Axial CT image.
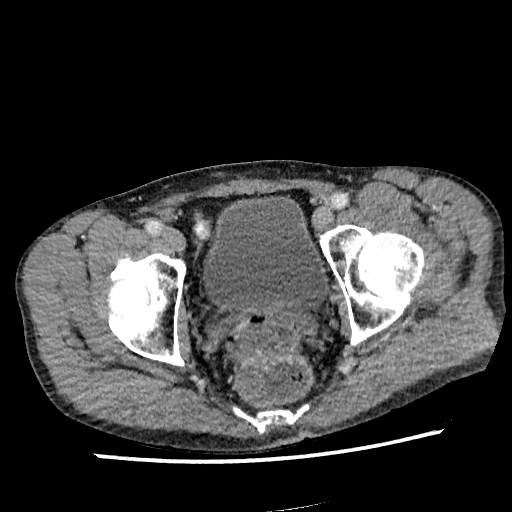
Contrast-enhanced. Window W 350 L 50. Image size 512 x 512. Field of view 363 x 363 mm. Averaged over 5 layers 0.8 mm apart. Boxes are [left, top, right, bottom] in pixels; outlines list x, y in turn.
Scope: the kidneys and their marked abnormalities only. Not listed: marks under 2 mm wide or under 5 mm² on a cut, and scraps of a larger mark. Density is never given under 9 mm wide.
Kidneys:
No kidney is on this slice, which lies about 13 cm below the level of the kidneys.